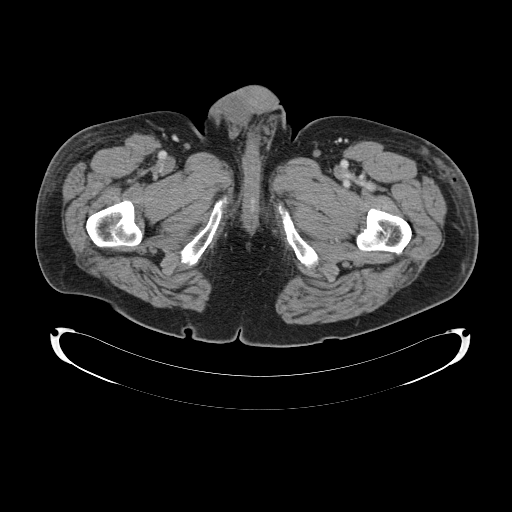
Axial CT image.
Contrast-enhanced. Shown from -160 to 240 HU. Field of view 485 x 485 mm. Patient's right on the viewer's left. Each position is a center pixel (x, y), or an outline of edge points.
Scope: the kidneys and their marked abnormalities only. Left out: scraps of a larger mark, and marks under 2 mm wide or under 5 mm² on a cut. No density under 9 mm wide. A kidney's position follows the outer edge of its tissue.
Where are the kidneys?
The slice lies below the level of the kidneys, by about 22 cm; no kidney tissue is cut.
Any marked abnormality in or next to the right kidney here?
No.
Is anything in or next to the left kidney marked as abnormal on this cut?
No.